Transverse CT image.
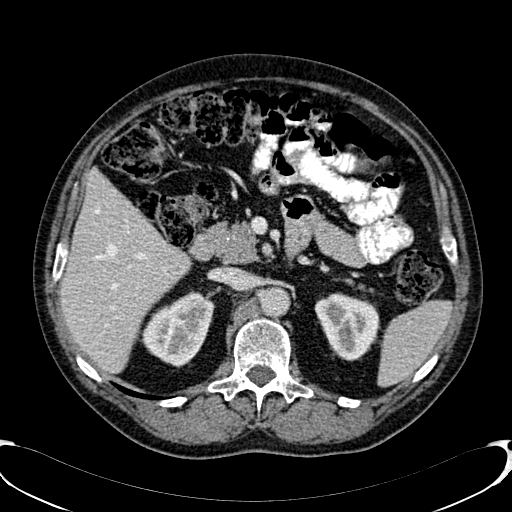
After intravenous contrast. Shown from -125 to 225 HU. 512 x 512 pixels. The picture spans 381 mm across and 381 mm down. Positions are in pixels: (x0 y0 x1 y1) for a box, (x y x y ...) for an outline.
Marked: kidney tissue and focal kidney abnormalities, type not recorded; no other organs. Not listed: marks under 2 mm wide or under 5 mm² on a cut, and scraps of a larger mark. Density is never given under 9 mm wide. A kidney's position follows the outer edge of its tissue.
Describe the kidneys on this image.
The right renal parenchyma is at (142 292 216 368), cut through its upper pole. Left kidney (313 294 381 363), at the level of its upper pole.
No focal abnormality is marked in either kidney on this image.